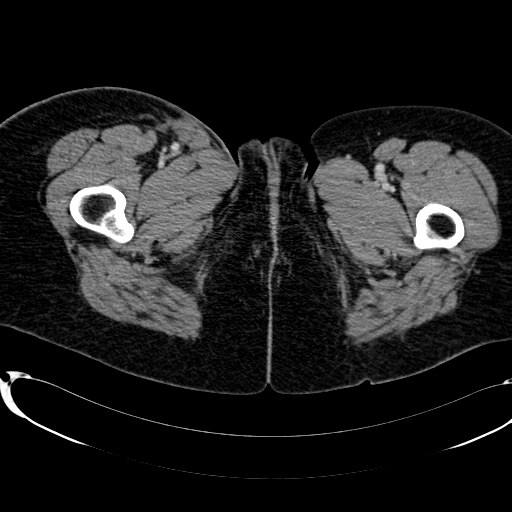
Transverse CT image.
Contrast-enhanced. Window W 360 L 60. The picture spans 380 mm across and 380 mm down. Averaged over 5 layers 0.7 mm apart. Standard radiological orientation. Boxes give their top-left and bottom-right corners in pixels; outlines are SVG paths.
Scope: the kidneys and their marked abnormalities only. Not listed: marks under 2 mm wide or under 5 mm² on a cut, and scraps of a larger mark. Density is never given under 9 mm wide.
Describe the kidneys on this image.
No kidney is on this slice, which lies about 21 cm below the level of the kidneys.